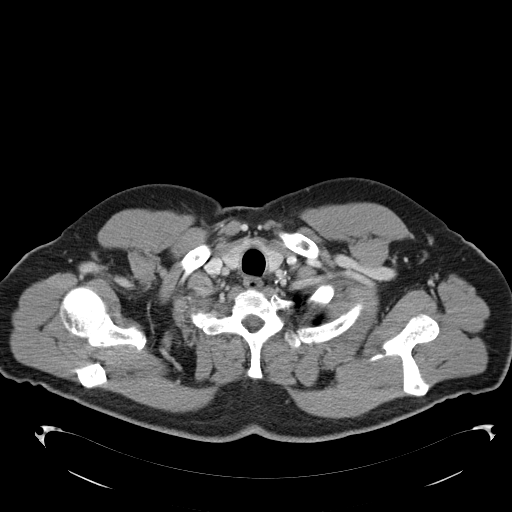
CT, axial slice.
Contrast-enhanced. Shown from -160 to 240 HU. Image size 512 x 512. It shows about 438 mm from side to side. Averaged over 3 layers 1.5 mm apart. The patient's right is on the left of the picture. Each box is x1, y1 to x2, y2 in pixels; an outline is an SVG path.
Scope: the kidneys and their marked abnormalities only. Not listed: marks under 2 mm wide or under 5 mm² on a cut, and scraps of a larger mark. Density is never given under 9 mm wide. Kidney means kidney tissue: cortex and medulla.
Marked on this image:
No kidney is on this slice, which lies roughly 27 cm above the level of the kidneys.